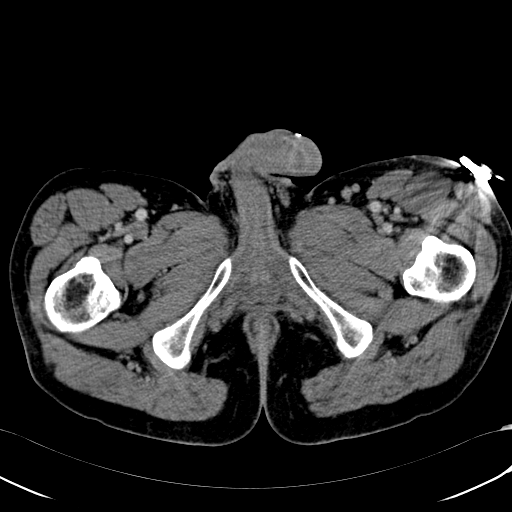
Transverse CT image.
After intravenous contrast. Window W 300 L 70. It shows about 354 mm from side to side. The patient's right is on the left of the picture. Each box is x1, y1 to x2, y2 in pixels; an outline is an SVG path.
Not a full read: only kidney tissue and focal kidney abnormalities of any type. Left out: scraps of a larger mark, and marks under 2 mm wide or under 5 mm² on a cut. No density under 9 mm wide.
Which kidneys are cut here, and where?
The slice lies below the level of the kidneys, by about 22 cm; no kidney tissue is cut.
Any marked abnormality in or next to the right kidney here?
No.
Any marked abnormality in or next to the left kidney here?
No.